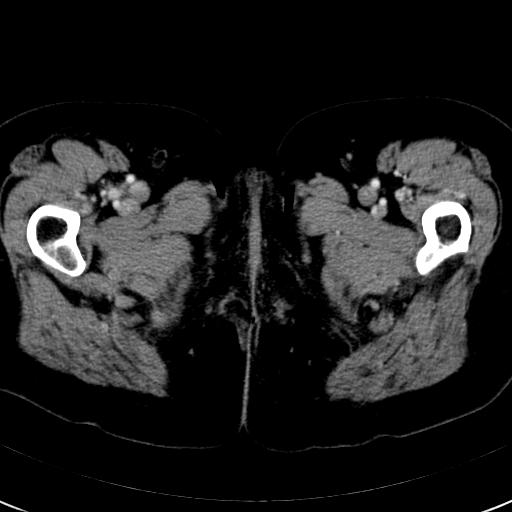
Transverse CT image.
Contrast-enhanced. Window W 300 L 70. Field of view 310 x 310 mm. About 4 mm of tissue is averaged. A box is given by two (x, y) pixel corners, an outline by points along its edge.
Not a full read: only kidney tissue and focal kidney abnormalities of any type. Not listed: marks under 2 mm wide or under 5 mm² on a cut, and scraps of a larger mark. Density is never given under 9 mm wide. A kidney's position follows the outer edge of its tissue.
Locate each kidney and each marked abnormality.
The slice lies below the level of the kidneys, by about 27 cm; no kidney tissue is cut.